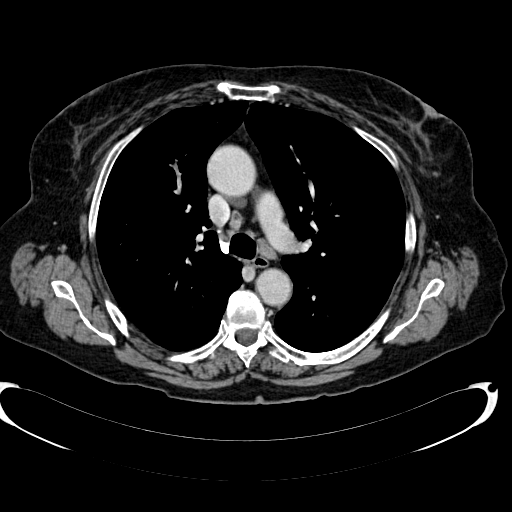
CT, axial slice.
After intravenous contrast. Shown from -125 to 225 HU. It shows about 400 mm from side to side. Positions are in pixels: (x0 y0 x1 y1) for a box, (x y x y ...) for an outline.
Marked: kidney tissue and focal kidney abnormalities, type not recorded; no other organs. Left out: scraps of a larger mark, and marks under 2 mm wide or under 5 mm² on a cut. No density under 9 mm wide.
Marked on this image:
No kidney is on this slice, which lies about 19 cm above the level of the kidneys.